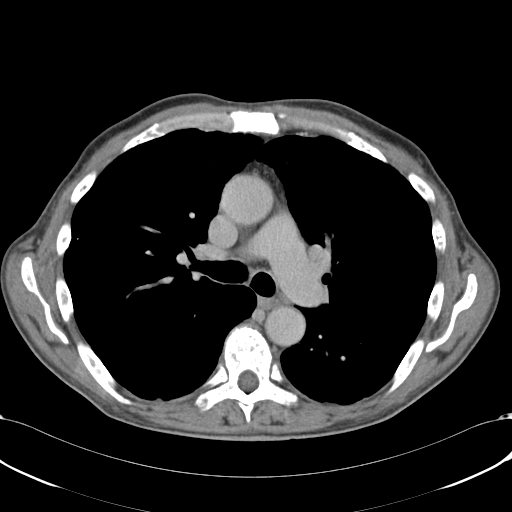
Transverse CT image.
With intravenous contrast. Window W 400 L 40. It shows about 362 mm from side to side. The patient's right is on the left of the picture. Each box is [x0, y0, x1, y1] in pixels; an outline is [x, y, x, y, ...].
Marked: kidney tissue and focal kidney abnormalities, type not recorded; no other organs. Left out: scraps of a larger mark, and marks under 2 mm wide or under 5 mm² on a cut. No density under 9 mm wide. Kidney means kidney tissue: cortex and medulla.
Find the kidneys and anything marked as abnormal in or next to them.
This slice is about 16 cm above the level of the kidneys and shows no kidney.